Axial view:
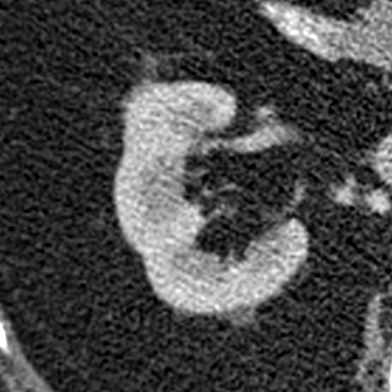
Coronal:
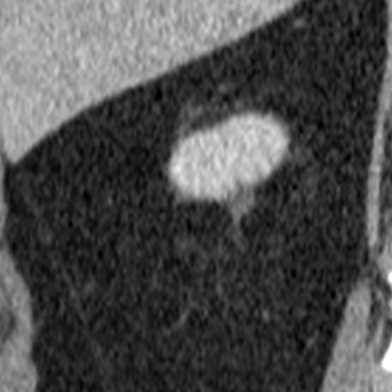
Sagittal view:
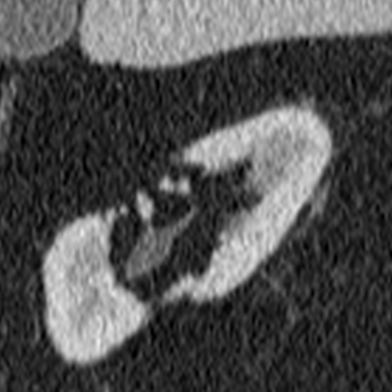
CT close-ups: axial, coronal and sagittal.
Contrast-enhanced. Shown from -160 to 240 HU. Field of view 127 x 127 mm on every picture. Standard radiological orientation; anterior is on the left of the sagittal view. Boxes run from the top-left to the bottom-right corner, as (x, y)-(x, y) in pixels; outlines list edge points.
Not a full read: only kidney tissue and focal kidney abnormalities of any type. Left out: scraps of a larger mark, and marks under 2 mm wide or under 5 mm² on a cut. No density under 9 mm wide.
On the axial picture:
Right kidney tissue: outline (152, 83) (212, 83) (215, 86) (220, 86) (232, 92) (236, 97) (235, 114) (233, 119) (224, 128) (218, 131) (203, 129) (196, 134) (188, 158) (188, 166) (182, 178) (182, 192) (179, 196) (179, 199) (189, 207) (196, 208) (199, 216) (204, 219) (205, 222) (204, 229) (199, 232) (191, 245) (191, 251) (195, 255) (217, 255) (221, 258) (222, 265) (226, 269) (237, 269) (249, 260) (255, 251) (256, 244) (262, 241) (281, 222) (287, 219) (300, 219) (306, 228) (306, 242) (309, 247) (300, 266) (284, 282) (283, 286) (260, 306) (254, 306) (244, 300) (239, 300) (230, 311) (216, 316) (212, 314) (188, 314) (163, 303) (157, 297) (148, 282) (148, 277) (145, 272) (145, 257) (142, 251) (123, 232) (123, 226) (117, 220) (117, 212) (114, 207) (114, 174) (115, 171) (120, 169) (120, 155) (123, 151) (123, 143) (125, 141) (123, 139) (123, 101) (135, 89) (149, 86).
10 x 9 mm lesion of the right kidney, posterior part, at (223, 298)-(259, 330).
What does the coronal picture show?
Right kidney tissue: outline (244, 111) (267, 112) (276, 118) (289, 132) (290, 142) (284, 151) (283, 160) (264, 176) (256, 187) (248, 190) (234, 190) (226, 198) (216, 201) (212, 199) (192, 199) (180, 193) (168, 183) (166, 174) (167, 164) (179, 146) (181, 139) (211, 128) (220, 121).
Lesion of the right kidney, 11 x 9 mm, at (223, 188)-(259, 220).
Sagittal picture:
Right kidney tissue: in two parts, outline (93, 212) (104, 214) (108, 218) (109, 252) (115, 275) (118, 281) (127, 287) (137, 300) (145, 303) (145, 318) (138, 329) (123, 343) (108, 353) (98, 364) (71, 365) (56, 351) (49, 332) (49, 318) (45, 307) (45, 262) (50, 247) (59, 238) (63, 229) and outline (276, 106) (306, 106) (316, 111) (325, 121) (326, 127) (331, 135) (331, 161) (324, 169) (325, 175) (320, 184) (320, 188) (312, 193) (311, 198) (301, 202) (303, 207) (299, 212) (300, 216) (288, 230) (278, 248) (263, 260) (234, 291) (210, 301) (197, 301) (192, 295) (192, 285) (198, 282) (209, 271) (216, 247) (251, 215) (251, 210) (259, 207) (265, 201) (265, 197) (260, 193) (262, 188) (259, 182) (267, 179) (252, 174) (252, 168) (259, 164) (252, 158) (240, 157) (232, 162) (223, 163) (215, 171) (204, 171) (197, 162) (188, 161) (188, 155) (183, 150) (198, 143) (205, 135) (210, 134) (214, 130) (230, 129) (242, 121) (249, 120) (263, 111) (268, 111).
Lesion of the right kidney, posterior part, 12 x 8 mm, outline (326, 184) (329, 185) (330, 189) (327, 196) (326, 206) (321, 214) (314, 217) (310, 217) (309, 216) (309, 209) (311, 207) (308, 204) (301, 201) (309, 199) (314, 190) (318, 190).
The lesion at (223, 298)-(259, 330) (axial), (223, 188)-(259, 220) (coronal) and (299, 182)-(332, 219) (sagittal) is one and the same: right kidney, 10 x 9 x 11 mm (transverse x AP x craniocaudal).